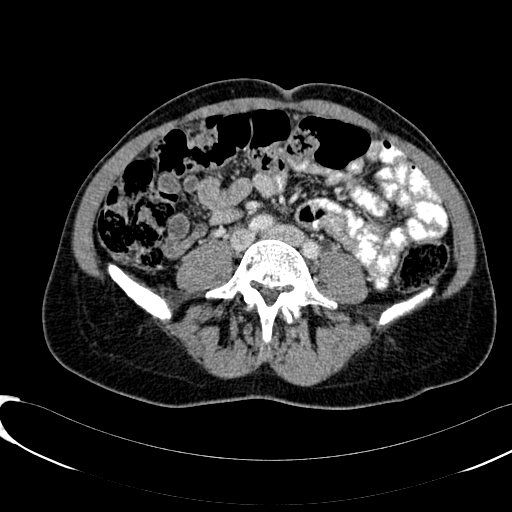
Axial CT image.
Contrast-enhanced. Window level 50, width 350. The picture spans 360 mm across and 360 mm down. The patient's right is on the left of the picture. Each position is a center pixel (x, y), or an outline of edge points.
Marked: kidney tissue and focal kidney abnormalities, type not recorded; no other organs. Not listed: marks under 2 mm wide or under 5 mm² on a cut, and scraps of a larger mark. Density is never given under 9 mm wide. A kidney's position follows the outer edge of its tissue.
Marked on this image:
This slice is less than 3 cm below the level of the kidneys and shows no kidney.